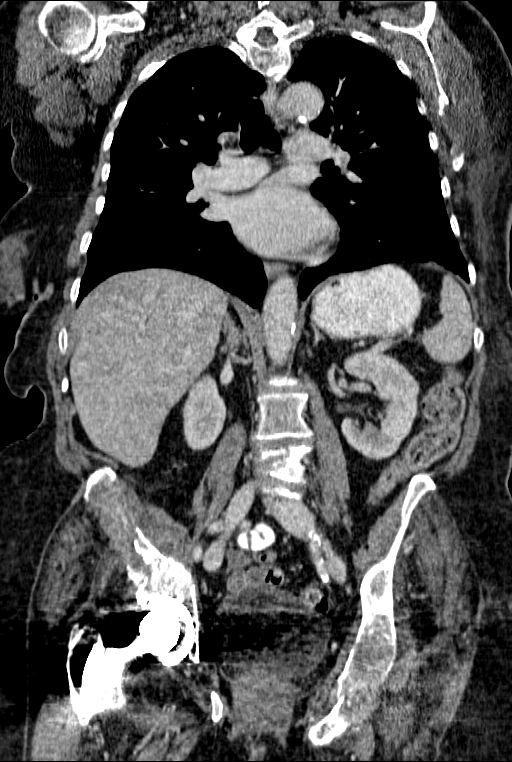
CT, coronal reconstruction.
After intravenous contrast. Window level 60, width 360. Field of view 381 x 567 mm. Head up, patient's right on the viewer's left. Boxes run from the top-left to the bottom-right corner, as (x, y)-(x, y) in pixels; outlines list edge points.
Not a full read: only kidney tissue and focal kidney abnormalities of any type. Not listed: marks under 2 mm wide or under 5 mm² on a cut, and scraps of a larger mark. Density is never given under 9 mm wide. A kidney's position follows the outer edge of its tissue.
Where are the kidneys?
Right kidney tissue: (181, 375)-(228, 454). The left renal parenchyma is at (339, 351)-(420, 462).
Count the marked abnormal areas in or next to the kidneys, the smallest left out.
None.
No focal abnormality is marked in either kidney on this image.